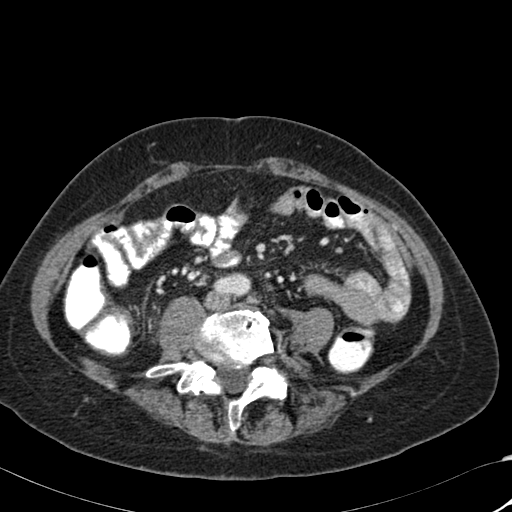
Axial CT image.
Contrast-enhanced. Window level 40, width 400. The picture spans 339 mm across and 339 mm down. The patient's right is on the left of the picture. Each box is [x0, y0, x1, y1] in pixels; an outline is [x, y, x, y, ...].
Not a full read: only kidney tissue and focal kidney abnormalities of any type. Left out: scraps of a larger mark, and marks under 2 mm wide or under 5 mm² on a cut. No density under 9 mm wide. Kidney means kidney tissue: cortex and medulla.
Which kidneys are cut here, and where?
This slice is less than 3 cm below the level of the kidney and shows no kidney.
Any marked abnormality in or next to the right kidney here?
No.
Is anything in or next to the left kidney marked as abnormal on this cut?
No.